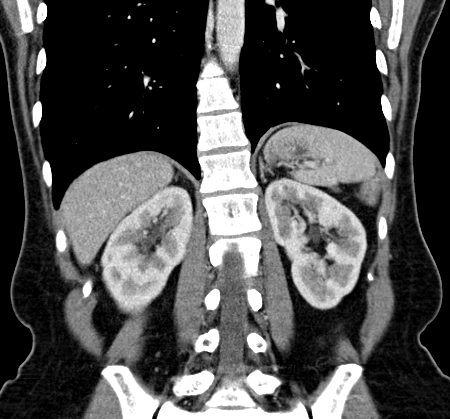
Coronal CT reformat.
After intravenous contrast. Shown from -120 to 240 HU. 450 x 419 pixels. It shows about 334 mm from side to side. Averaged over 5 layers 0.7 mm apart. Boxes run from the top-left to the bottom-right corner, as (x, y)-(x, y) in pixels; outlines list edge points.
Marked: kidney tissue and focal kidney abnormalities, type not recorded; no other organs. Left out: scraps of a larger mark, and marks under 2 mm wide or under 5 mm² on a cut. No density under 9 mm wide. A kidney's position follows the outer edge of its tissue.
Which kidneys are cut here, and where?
The right renal parenchyma is at (100, 186)-(195, 311). Left kidney tissue: (263, 178)-(368, 310).
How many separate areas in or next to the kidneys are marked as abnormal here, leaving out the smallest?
None.
No focal abnormality is recorded in either kidney on this cut.